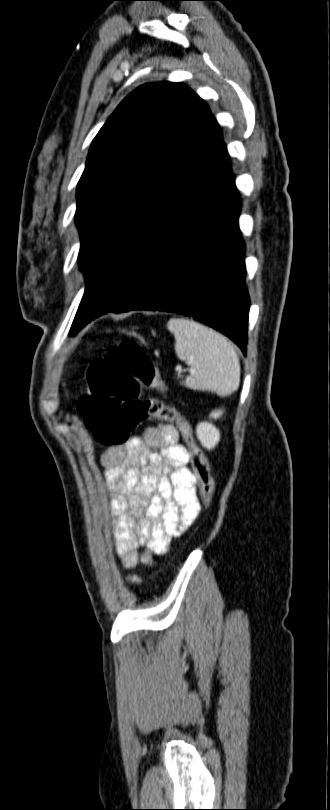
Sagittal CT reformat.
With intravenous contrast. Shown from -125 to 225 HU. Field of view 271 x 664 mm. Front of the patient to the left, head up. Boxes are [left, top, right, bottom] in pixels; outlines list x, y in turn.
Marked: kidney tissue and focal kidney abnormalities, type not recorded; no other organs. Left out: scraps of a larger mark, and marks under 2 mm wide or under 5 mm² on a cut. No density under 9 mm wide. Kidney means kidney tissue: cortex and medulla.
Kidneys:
Left kidney [194, 408, 226, 452].
No abnormality is recorded in the left kidney on this cut.